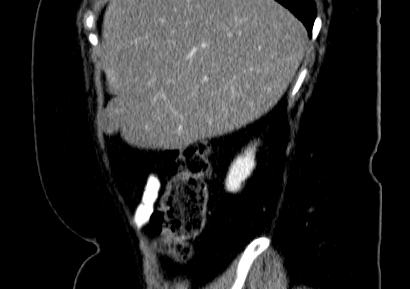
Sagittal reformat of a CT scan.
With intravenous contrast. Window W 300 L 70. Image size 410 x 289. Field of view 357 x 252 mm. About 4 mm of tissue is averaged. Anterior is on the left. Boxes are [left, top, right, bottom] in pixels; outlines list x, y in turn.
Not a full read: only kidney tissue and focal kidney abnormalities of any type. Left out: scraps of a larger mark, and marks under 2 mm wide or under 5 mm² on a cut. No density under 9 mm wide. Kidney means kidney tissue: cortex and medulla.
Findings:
Right kidney tissue: outline [252, 146, 255, 148, 255, 167, 252, 170, 248, 178, 237, 191, 229, 191, 226, 186, 229, 169, 236, 157, 239, 156, 248, 148, 250, 148].
No focal lesion is recorded in the right kidney on this cut.